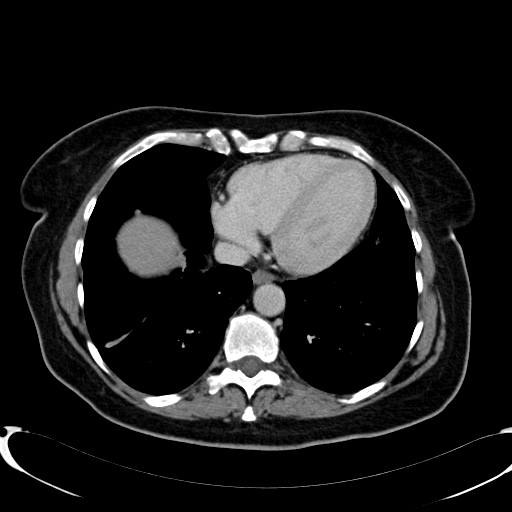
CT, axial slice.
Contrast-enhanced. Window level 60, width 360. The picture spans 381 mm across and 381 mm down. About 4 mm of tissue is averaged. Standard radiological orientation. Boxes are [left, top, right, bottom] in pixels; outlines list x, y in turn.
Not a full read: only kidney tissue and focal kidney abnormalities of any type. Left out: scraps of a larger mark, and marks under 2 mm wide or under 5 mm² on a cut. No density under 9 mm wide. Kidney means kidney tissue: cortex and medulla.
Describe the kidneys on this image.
No kidney is on this slice, which lies roughly 6 cm above the level of the kidneys.